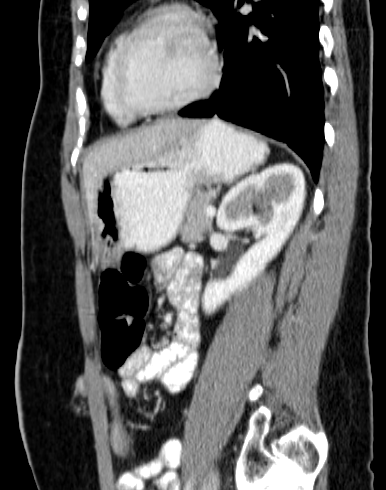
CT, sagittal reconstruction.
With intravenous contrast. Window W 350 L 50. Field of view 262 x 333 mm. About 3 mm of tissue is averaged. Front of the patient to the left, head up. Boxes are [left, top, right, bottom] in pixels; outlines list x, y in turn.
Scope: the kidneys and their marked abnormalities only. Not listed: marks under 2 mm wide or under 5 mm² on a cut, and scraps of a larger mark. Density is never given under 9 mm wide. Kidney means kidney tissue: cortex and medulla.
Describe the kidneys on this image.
Left kidney [200, 161, 308, 315].
The left kidney shows no marked lesion here.